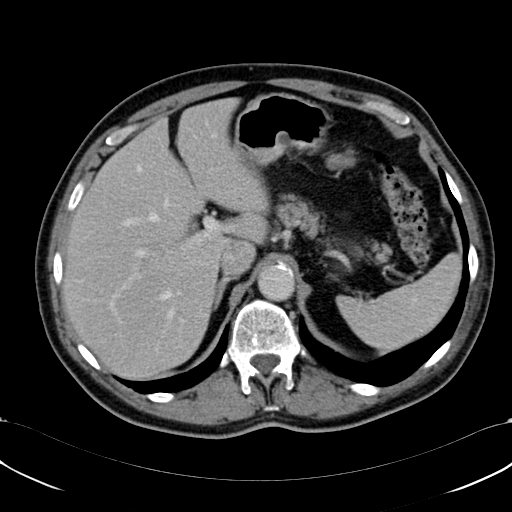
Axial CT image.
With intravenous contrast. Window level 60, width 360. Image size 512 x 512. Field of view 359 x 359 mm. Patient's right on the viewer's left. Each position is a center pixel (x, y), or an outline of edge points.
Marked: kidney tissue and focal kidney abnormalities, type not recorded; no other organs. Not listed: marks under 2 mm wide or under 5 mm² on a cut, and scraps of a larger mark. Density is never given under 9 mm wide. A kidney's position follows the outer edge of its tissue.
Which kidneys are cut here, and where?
This slice is less than 3 cm above the level of the kidneys and shows no kidney.
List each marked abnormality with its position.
None.